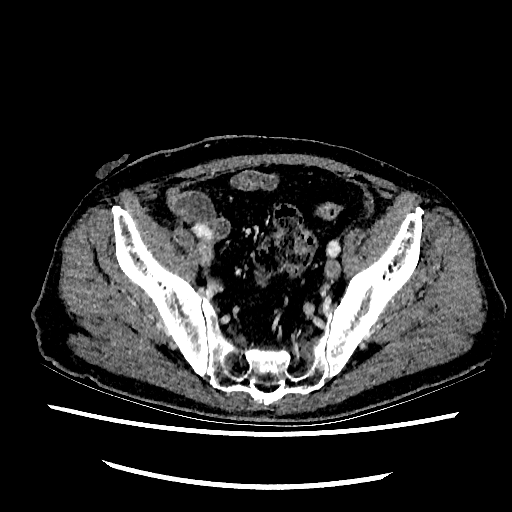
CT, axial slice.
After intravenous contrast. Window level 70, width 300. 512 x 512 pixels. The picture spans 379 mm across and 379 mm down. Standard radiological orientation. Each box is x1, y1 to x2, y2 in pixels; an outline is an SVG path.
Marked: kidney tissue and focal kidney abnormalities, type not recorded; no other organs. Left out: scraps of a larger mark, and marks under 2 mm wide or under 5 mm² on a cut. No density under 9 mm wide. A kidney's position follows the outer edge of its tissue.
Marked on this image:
No kidney is on this slice, which lies about 12 cm below the level of the kidneys.